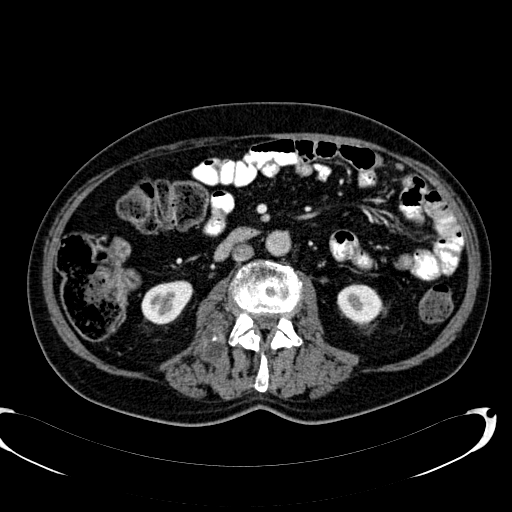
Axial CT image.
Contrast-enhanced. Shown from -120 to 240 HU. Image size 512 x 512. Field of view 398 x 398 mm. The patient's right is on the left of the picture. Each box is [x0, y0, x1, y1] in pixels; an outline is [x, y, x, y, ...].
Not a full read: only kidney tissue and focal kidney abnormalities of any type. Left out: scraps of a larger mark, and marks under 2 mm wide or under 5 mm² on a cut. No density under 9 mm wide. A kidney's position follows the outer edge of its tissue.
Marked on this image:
Right kidney [140, 279, 195, 326], at the level of its lower pole. Left kidney tissue: [335, 283, 384, 324], cut through its lower pole.
The left kidney shows no marked focal lesion here.